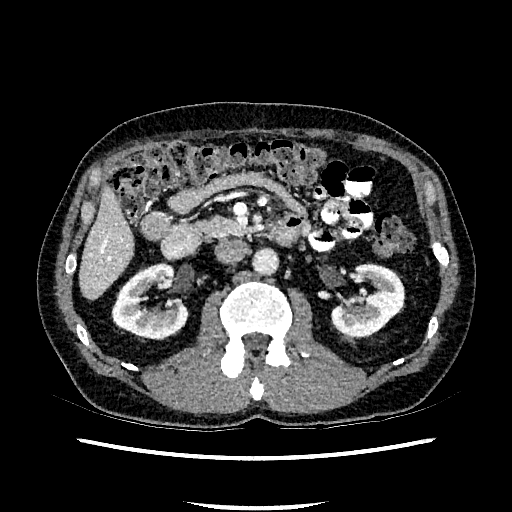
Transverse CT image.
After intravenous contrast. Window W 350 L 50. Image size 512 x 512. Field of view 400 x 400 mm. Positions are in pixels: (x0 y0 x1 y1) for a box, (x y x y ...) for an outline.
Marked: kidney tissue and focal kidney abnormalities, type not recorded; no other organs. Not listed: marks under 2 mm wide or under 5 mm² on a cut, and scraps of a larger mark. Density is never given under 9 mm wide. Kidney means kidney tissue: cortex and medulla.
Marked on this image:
Right kidney tissue: (110 263 189 341); the slice crosses its interpolar region. Left kidney tissue: (330 262 407 339); the slice crosses its interpolar region.
No abnormality is recorded in either kidney on this cut.